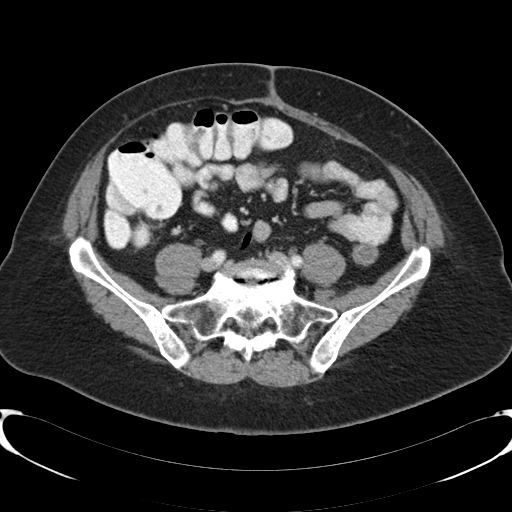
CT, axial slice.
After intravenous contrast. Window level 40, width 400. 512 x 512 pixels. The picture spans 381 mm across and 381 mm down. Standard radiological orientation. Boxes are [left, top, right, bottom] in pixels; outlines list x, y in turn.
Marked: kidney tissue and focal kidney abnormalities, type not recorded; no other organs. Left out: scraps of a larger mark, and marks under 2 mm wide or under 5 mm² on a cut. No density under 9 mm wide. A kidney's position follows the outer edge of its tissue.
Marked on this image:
This slice is roughly 5 cm below the level of the kidneys and shows no kidney.